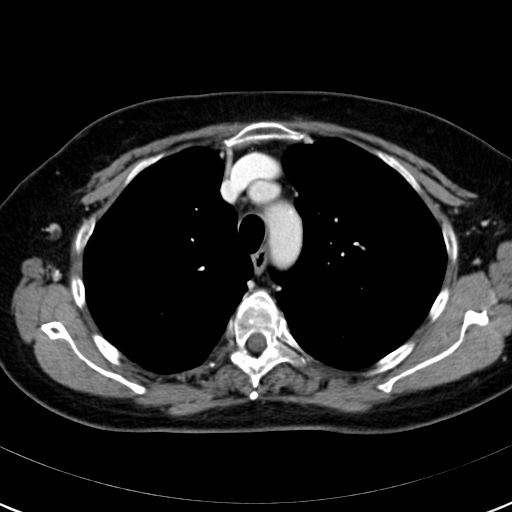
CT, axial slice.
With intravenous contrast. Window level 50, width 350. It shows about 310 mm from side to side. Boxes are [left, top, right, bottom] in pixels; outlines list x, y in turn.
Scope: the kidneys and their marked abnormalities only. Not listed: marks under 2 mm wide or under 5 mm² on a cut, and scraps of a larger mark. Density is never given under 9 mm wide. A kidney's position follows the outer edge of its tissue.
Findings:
This slice is about 18 cm above the level of the kidneys and shows no kidney.